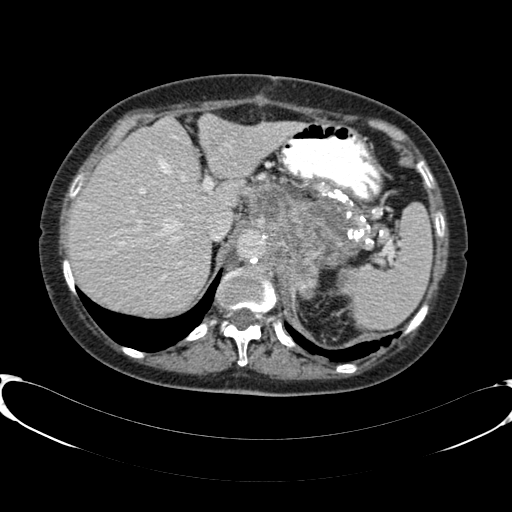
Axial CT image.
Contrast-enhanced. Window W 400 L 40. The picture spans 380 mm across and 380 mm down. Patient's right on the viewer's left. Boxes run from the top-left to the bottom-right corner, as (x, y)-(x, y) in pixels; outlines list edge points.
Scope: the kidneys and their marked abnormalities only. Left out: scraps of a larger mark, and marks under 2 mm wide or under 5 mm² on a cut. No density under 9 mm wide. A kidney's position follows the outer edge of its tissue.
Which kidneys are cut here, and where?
The slice lies above the level of the kidney, by about 4 cm; no kidney tissue is cut.
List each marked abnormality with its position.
None.